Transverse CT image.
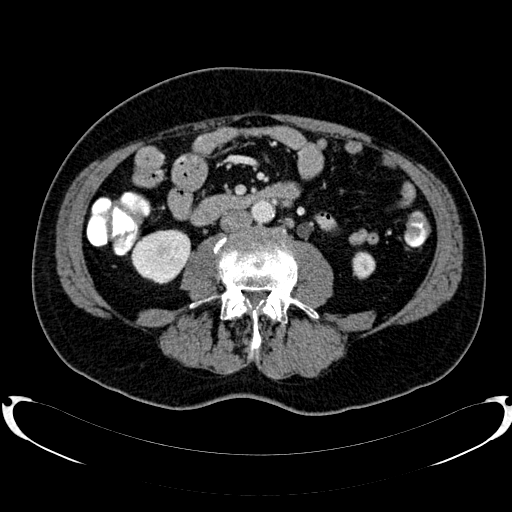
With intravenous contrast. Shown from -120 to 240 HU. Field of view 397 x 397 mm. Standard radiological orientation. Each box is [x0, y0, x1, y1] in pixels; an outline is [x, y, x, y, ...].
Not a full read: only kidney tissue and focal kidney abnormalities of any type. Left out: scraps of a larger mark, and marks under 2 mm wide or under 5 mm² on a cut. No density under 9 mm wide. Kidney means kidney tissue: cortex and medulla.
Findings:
Right kidney tissue: [130, 228, 192, 283]; the slice crosses its lower third. The left renal parenchyma is at [350, 249, 377, 281], at the level of its lower third.
No lesion is recorded in either kidney on this cut.